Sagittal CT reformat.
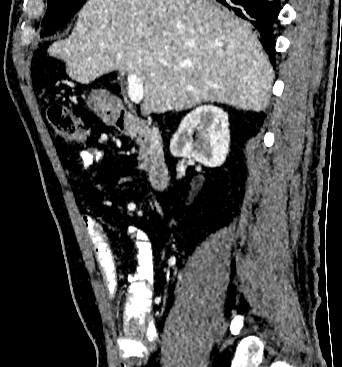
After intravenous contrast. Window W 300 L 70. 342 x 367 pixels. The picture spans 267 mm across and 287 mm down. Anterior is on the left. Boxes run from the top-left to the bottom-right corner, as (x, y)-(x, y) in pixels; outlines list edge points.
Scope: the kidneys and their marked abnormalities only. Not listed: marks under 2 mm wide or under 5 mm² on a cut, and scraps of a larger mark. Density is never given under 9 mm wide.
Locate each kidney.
Right kidney tissue: outline (206, 104) (220, 107) (227, 111) (229, 116) (228, 123) (230, 127) (229, 132) (231, 137) (230, 149) (226, 155) (226, 160) (222, 162) (218, 167) (213, 168) (206, 167) (201, 163) (187, 158) (173, 157) (169, 150) (170, 139) (183, 118) (190, 111).
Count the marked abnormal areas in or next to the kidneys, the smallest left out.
None.
No focal abnormality is marked in the right kidney on this image.